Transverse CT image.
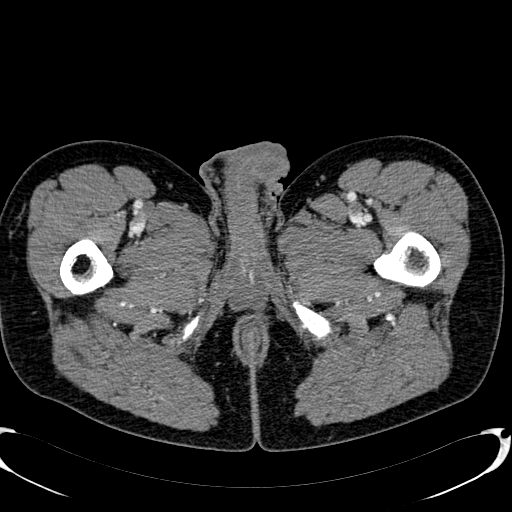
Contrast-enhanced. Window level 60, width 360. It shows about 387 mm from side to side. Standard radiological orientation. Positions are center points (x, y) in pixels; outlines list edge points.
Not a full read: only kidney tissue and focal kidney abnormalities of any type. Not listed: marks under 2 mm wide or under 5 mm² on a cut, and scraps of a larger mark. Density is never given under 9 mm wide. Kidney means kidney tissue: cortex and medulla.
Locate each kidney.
This slice is roughly 30 cm below the level of the kidney and shows no kidney.
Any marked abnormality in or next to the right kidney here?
No.
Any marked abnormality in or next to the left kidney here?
No.